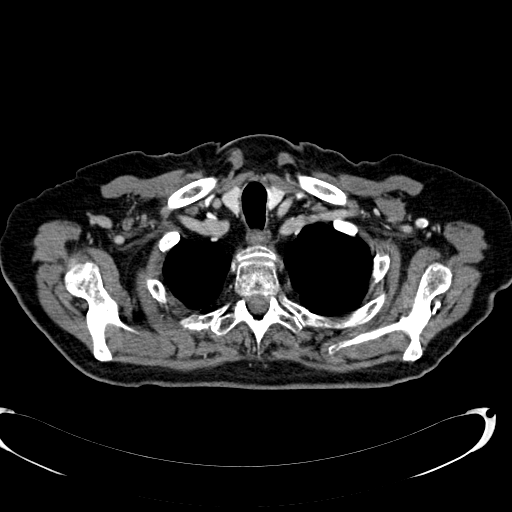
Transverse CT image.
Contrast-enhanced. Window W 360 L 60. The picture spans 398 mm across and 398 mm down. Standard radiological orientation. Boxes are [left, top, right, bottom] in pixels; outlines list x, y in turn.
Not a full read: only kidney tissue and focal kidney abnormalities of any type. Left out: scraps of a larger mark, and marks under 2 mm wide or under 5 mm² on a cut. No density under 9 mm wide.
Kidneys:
This slice is about 24 cm above the level of the kidneys and shows no kidney.